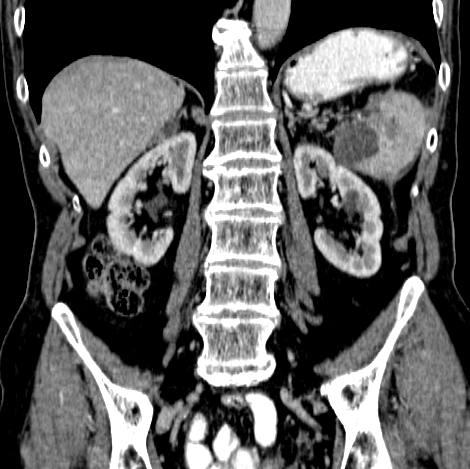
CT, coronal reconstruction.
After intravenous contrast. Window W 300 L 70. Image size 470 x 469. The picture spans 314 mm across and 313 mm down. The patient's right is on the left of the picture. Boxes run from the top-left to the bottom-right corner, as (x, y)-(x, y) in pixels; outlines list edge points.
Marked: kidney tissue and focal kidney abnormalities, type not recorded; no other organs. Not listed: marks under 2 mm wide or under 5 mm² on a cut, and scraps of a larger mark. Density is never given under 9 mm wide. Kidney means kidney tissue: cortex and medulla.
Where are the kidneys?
Right kidney tissue: outline (186, 132) (193, 135) (196, 139) (196, 157) (193, 166) (192, 181) (189, 188) (183, 193) (178, 193) (174, 189) (165, 177) (165, 161) (161, 158) (158, 161) (158, 163) (148, 172) (147, 177) (140, 183) (138, 190) (133, 197) (132, 217) (129, 220) (129, 221) (131, 229) (137, 235) (138, 235) (141, 232) (143, 227) (146, 229) (145, 234) (147, 236) (149, 236) (154, 231) (158, 231) (162, 227) (170, 227) (173, 231) (173, 240) (169, 244) (168, 249) (159, 262) (153, 267) (141, 267) (138, 263) (135, 262) (133, 258) (129, 258) (125, 254) (121, 254) (115, 249) (112, 244) (111, 235) (109, 233) (108, 227) (108, 218) (111, 212) (109, 203) (118, 183) (126, 176) (129, 169) (144, 156) (145, 153) (148, 153) (152, 148) (155, 148) (157, 144) (160, 144) (166, 139) (170, 139) (175, 135) (181, 135). Left kidney tissue: outline (302, 142) (306, 142) (308, 144) (311, 144) (317, 148) (321, 148) (324, 150) (335, 162) (338, 162) (341, 166) (351, 171) (364, 182) (373, 191) (379, 200) (380, 218) (383, 225) (382, 237) (380, 240) (382, 255) (381, 267) (373, 276) (370, 276) (368, 278) (359, 278) (357, 276) (352, 276) (348, 272) (343, 272) (337, 269) (325, 258) (317, 244) (314, 242) (314, 232) (317, 227) (323, 227) (326, 231) (328, 231) (331, 234) (335, 240) (339, 240) (343, 243) (346, 243) (352, 250) (354, 248) (356, 241) (358, 239) (358, 234) (361, 230) (362, 222) (361, 217) (357, 213) (359, 209) (360, 194) (355, 189) (348, 189) (344, 195) (347, 201) (344, 205) (341, 204) (341, 196) (339, 190) (329, 182) (321, 182) (318, 185) (317, 191) (314, 195) (309, 198) (304, 197) (298, 188) (294, 168) (294, 153).
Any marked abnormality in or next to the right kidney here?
No. The right kidney shows no marked focal abnormality here.
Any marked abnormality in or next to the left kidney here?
Yes. Focal abnormality of the left kidney, interpolar region, 1.8 x 1.2 cm, outline (347, 189) (356, 189) (360, 193) (359, 210) (351, 216) (346, 215) (343, 210) (347, 201) (344, 194); about 20 HU inside, lower than the kidney tissue beside it (about 115 HU).